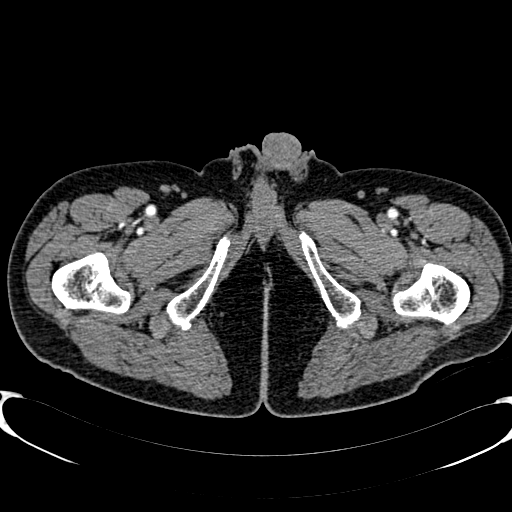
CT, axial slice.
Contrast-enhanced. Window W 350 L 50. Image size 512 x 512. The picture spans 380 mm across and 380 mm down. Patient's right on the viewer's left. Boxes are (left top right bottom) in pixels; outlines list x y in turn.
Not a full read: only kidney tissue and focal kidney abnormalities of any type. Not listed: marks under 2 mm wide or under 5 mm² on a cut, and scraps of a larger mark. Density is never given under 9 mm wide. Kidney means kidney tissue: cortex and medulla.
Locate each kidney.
This slice is roughly 26 cm below the level of the kidneys and shows no kidney.
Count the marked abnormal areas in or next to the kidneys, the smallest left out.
None.